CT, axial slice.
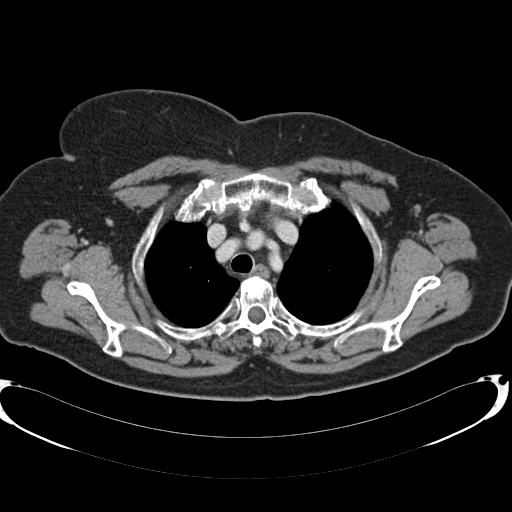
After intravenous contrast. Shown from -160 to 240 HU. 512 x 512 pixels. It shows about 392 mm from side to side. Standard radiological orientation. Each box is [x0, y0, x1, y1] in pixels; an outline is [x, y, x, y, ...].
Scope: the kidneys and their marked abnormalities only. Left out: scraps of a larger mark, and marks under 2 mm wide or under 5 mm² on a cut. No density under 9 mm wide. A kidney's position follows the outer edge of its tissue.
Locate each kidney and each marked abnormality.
This slice is about 19 cm above the level of the kidneys and shows no kidney.